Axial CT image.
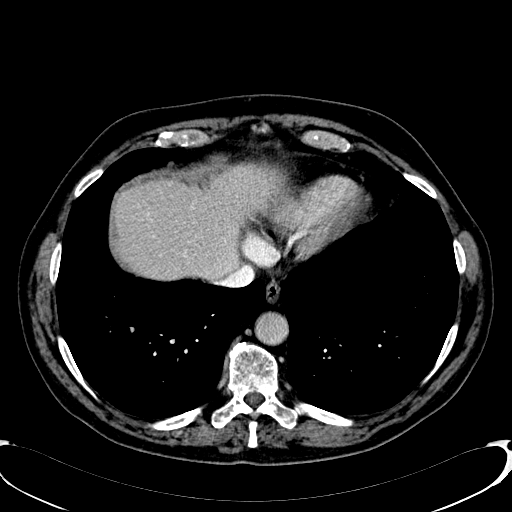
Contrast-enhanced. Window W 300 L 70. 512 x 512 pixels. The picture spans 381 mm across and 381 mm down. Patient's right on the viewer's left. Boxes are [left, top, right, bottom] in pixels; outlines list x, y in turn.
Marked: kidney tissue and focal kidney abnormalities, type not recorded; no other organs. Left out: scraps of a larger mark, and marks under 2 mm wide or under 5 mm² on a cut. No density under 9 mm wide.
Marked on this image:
This slice is roughly 8 cm above the level of the kidneys and shows no kidney.